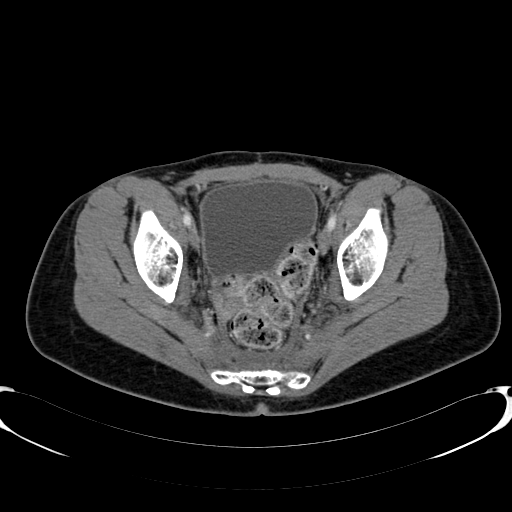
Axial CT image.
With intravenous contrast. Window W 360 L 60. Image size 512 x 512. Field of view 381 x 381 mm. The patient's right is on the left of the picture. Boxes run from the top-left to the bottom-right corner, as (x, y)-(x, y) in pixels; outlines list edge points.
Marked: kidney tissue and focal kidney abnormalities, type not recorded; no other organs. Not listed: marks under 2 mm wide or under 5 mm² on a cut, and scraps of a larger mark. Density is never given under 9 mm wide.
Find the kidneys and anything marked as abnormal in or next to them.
The slice lies below the level of the kidneys, by roughly 12 cm; no kidney tissue is cut.